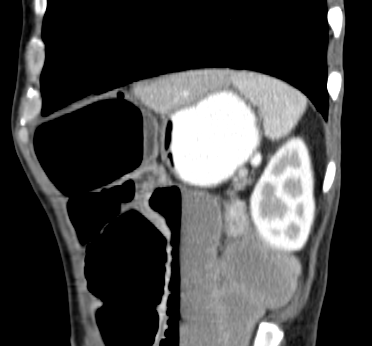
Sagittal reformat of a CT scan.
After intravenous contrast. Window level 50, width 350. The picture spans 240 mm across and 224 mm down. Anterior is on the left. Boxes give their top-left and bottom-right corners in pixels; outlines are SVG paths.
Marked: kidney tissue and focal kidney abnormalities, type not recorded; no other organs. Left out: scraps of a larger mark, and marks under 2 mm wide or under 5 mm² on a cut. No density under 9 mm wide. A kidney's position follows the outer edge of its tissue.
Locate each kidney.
Left kidney tissue: outline M294 139L301 140L307 149L306 152L310 162L314 182V208L312 214V225L305 243L296 250L286 251L270 245L263 239L252 218V197L256 185L266 171L270 162L284 146Z.
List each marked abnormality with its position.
No focal lesion is recorded in the left kidney on this cut.